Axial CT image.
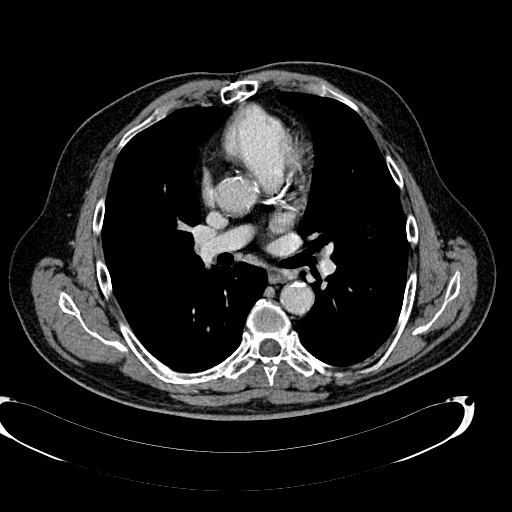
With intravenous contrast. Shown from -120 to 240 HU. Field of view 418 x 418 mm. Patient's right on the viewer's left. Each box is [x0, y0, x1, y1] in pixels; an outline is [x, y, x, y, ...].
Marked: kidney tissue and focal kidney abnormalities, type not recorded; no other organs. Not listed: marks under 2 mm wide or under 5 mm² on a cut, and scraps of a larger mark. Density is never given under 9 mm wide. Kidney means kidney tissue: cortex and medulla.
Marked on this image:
The slice lies above the level of the kidneys, by about 15 cm; no kidney tissue is cut.